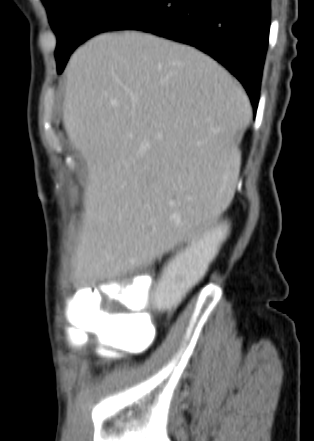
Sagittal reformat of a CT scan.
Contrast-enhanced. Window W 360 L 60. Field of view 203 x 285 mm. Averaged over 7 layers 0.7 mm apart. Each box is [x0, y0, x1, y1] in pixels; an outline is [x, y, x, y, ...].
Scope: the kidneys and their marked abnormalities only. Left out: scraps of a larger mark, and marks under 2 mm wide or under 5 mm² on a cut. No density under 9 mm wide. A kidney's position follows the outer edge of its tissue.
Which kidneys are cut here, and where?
The right renal parenchyma is at [152, 220, 231, 314].
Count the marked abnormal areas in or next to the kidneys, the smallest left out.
None to list on this cut.